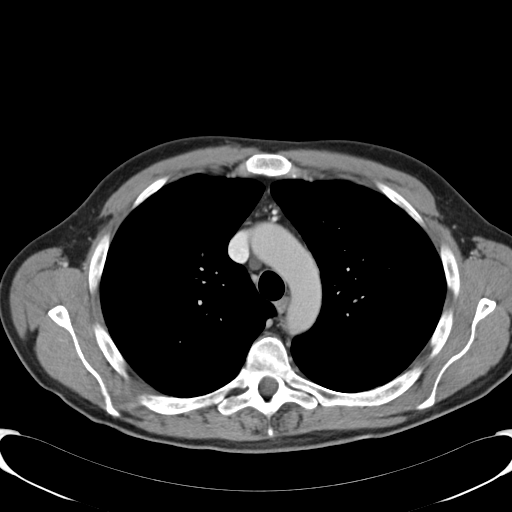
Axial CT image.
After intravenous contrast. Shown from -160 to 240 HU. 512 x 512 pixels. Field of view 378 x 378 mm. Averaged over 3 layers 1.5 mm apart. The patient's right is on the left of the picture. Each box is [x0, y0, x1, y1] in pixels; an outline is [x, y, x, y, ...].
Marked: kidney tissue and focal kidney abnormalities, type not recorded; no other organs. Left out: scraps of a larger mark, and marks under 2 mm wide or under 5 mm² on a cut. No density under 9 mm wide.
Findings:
This slice is roughly 21 cm above the level of the kidney and shows no kidney.